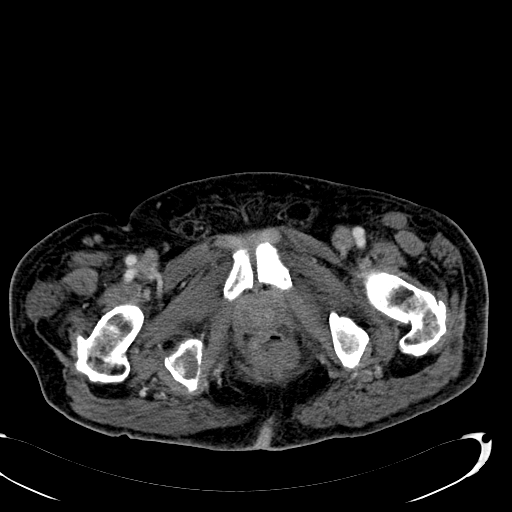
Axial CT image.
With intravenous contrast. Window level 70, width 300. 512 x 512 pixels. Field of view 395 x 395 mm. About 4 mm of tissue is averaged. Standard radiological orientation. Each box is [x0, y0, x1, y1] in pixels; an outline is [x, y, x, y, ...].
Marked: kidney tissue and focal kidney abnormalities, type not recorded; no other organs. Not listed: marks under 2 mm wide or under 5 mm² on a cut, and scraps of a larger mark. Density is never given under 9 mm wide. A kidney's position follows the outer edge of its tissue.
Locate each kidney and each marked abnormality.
This slice is about 15 cm below the level of the kidneys and shows no kidney.